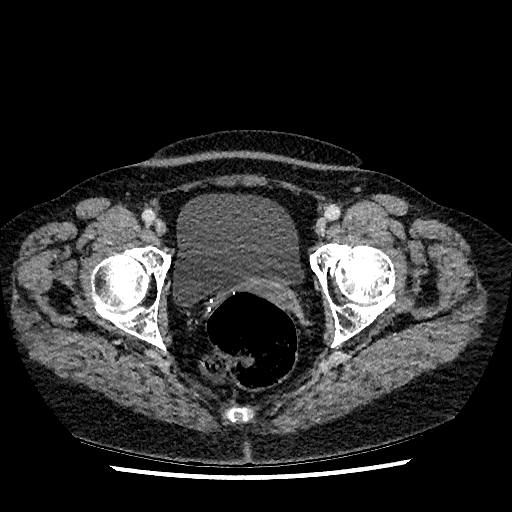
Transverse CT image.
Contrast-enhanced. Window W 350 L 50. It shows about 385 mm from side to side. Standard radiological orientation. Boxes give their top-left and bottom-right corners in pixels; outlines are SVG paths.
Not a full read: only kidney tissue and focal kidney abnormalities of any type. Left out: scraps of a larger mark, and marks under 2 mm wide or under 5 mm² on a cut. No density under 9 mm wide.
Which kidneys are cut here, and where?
This slice is about 17 cm below the level of the kidneys and shows no kidney.
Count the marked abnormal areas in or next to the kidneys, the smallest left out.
None.